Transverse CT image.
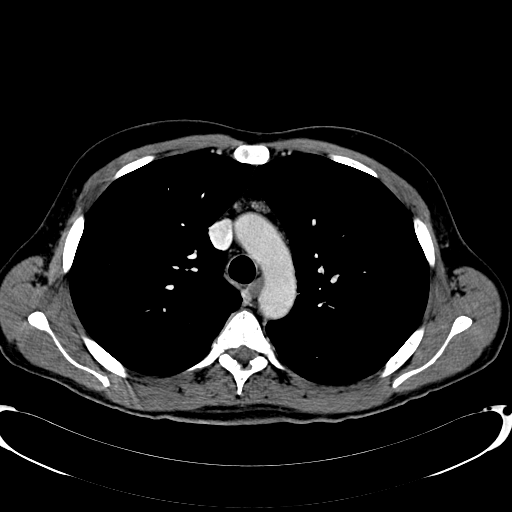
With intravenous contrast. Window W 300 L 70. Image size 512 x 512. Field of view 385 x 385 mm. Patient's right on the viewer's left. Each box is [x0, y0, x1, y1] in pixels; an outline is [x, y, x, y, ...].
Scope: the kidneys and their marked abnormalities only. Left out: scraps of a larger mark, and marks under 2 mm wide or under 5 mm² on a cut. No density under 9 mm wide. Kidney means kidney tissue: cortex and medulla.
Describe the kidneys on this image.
No kidney is on this slice, which lies about 22 cm above the level of the kidneys.